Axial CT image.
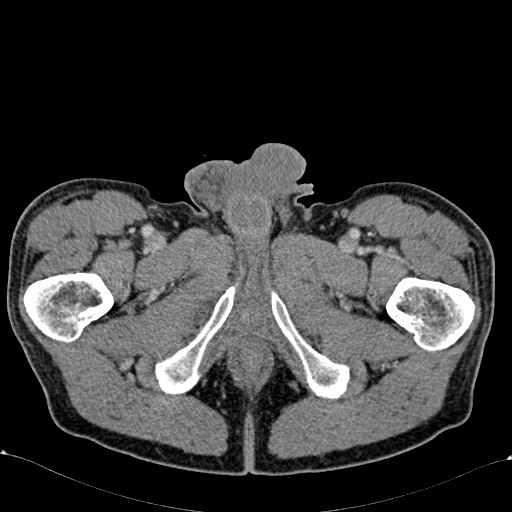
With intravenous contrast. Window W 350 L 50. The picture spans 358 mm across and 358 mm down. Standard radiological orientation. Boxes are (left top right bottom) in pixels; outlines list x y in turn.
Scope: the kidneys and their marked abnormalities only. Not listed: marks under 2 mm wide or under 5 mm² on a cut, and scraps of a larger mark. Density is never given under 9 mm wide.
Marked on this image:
The slice lies below the level of the kidney, by about 22 cm; no kidney tissue is cut.